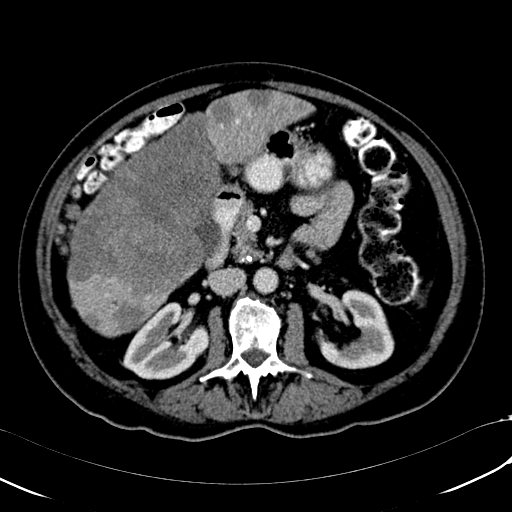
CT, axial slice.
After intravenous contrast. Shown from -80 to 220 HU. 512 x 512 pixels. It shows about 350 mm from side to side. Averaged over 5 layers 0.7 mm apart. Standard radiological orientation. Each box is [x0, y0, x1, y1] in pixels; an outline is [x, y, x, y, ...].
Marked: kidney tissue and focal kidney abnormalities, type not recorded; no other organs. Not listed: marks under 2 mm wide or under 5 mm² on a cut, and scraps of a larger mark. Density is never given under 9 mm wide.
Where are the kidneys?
Right kidney tissue: [122, 302, 211, 381]; the slice crosses its interpolar region. Left kidney [317, 288, 396, 369], cut through its interpolar region.
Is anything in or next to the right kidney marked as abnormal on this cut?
No. No focal abnormality is marked in the right kidney on this image.
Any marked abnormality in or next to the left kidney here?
No. The left kidney shows no marked focal lesion here.